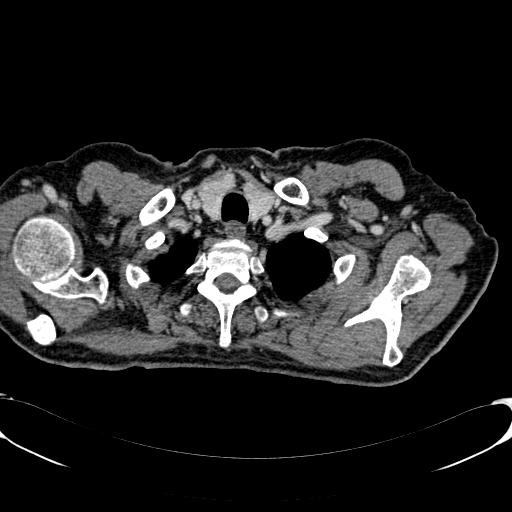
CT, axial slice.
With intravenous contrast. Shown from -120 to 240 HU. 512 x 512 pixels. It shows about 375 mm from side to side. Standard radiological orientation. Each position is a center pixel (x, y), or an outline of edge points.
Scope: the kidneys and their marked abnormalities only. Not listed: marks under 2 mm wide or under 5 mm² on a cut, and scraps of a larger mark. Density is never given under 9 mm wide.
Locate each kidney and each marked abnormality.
This slice is about 26 cm above the level of the kidneys and shows no kidney.